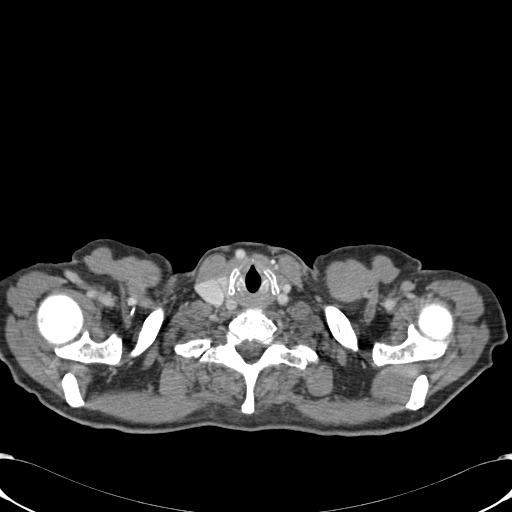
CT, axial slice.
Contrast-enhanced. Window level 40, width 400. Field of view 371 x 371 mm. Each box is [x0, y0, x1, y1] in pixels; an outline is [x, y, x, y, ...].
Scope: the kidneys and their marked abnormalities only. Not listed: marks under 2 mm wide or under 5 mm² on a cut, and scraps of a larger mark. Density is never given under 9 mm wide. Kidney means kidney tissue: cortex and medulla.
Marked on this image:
The slice lies above the level of the kidneys, by about 30 cm; no kidney tissue is cut.